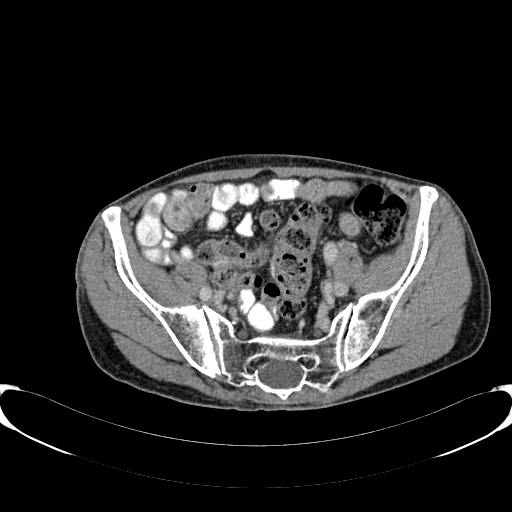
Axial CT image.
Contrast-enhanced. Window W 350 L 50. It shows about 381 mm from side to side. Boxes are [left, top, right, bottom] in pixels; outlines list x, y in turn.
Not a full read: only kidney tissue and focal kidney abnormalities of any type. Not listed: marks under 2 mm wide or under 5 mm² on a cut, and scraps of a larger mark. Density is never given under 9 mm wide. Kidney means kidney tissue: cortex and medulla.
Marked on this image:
This slice is about 6 cm below the level of the kidneys and shows no kidney.